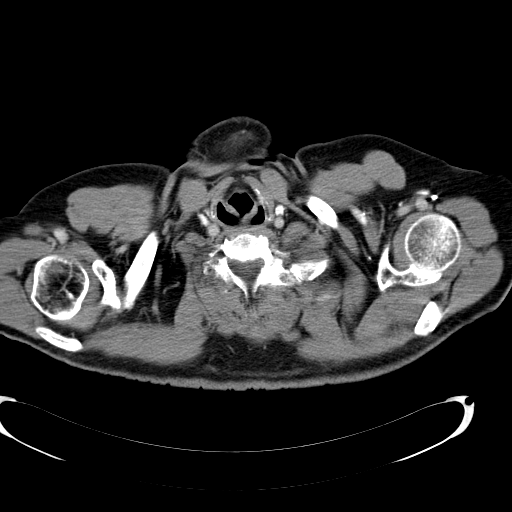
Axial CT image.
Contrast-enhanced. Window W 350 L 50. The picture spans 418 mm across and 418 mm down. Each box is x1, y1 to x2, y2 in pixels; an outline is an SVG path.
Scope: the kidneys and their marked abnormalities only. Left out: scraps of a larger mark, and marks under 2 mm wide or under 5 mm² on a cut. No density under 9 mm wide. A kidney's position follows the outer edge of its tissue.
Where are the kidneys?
No kidney is on this slice, which lies about 28 cm above the level of the kidneys.
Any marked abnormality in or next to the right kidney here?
No.
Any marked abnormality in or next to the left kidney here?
No.